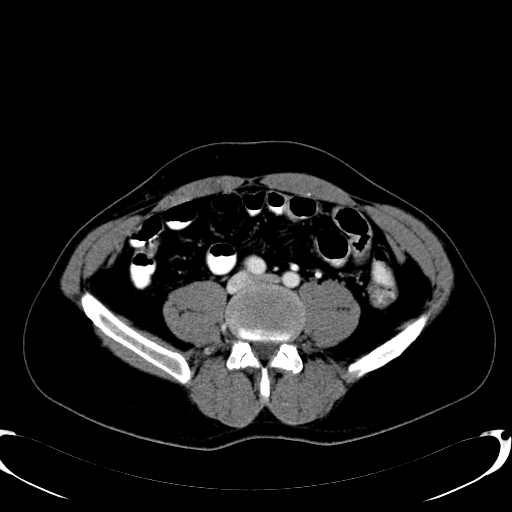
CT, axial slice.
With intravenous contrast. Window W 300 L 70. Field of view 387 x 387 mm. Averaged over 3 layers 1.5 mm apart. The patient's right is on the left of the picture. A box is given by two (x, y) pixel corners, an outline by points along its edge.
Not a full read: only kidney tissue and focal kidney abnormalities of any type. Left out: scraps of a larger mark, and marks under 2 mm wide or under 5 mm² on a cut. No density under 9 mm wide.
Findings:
The slice lies below the level of the kidney, by roughly 8 cm; no kidney tissue is cut.